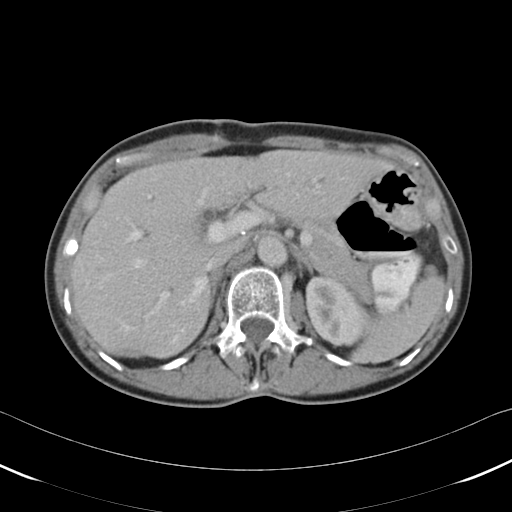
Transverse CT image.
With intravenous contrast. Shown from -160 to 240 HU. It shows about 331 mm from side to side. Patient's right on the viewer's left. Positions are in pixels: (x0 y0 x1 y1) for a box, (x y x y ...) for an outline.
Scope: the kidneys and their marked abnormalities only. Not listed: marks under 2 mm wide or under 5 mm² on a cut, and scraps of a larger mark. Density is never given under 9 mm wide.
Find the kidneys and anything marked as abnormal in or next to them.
No right kidney on this image. The left renal parenchyma is at (304 276 367 347), cut through its upper pole.
No focal abnormality is marked in the left kidney on this image.